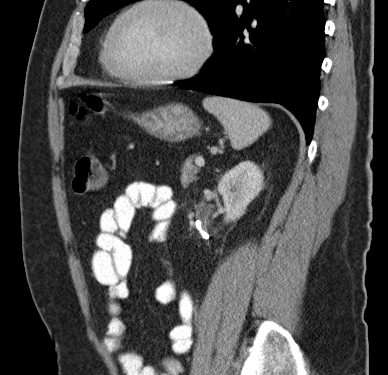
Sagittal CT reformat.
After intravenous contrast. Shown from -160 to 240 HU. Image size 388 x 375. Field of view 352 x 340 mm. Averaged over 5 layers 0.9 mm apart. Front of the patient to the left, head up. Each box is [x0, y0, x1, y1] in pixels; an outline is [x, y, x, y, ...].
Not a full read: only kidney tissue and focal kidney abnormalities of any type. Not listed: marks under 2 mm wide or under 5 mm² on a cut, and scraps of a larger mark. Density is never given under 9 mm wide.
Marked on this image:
Left kidney tissue: outline [245, 161, 254, 163, 261, 170, 264, 178, 264, 184, 245, 213, 241, 215, 238, 220, 225, 223, 223, 215, 223, 199, 219, 193, 218, 183, 225, 172, 239, 163].
No focal abnormality is marked in the left kidney on this image.